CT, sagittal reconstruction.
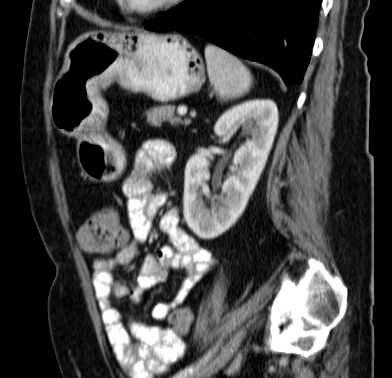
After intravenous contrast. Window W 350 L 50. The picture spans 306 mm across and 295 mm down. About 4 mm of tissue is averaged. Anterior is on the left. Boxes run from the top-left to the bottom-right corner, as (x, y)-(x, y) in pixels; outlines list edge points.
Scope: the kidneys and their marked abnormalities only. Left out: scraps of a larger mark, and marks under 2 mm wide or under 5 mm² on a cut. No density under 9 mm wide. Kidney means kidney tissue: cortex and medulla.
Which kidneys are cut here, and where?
Left kidney tissue: (181, 98)-(281, 242).
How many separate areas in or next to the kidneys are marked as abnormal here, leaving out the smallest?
One.
Abnormality of the left kidney, at (209, 193)-(225, 197); seen only at its margin on this cut.